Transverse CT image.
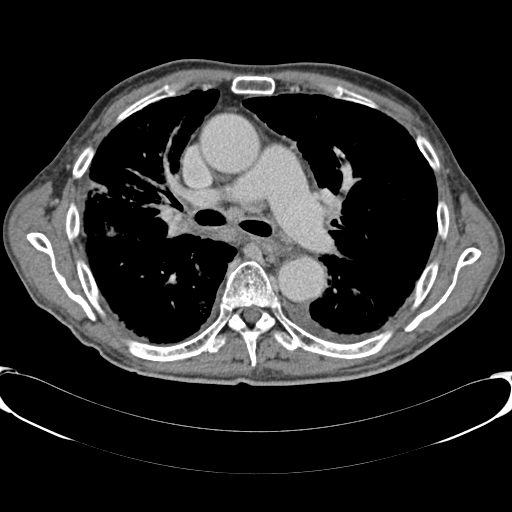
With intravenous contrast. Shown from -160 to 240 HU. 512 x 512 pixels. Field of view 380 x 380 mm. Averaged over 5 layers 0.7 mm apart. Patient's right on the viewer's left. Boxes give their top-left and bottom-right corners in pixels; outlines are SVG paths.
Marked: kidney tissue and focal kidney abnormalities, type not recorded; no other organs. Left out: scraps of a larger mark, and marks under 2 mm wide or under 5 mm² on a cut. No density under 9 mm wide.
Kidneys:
This slice is roughly 15 cm above the level of the kidneys and shows no kidney.